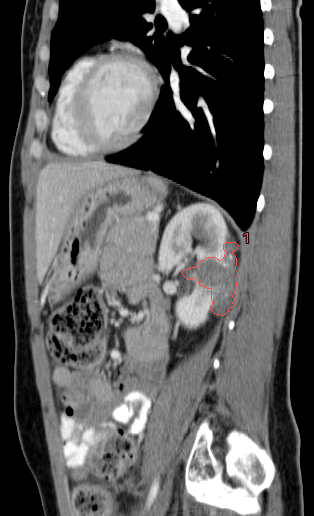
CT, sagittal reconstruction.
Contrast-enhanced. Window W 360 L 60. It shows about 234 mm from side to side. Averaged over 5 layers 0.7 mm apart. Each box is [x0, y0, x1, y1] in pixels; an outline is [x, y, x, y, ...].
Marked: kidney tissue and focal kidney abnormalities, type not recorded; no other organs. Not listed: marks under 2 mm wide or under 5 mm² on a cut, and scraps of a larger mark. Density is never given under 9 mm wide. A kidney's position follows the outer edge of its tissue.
Left kidney tissue: in two parts, outline [198, 202, 205, 202, 219, 210, 225, 222, 227, 227, 226, 232, 229, 235, 229, 240, 228, 244, 225, 246, 227, 255, 224, 261, 218, 262, 214, 259, 209, 259, 198, 264, 195, 258, 186, 258, 183, 262, 171, 270, 162, 269, 157, 264, 160, 248, 163, 241, 163, 236, 167, 226, 178, 212, 181, 212, 188, 206] and outline [197, 280, 203, 285, 213, 287, 213, 299, 216, 306, 210, 309, 208, 315, 201, 326, 190, 329, 184, 325, 178, 316, 177, 305, 180, 299, 189, 296, 192, 293].
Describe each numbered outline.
1. The left kidney has a lesion of 53 x 41 mm, posterior part, attenuation near 60 HU, darker than the nearby kidney tissue (about 135 HU).